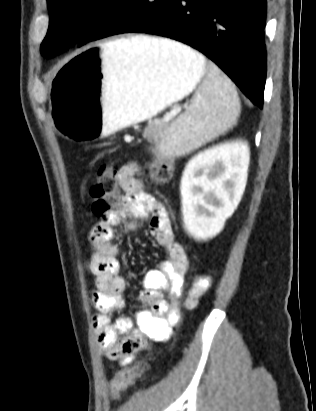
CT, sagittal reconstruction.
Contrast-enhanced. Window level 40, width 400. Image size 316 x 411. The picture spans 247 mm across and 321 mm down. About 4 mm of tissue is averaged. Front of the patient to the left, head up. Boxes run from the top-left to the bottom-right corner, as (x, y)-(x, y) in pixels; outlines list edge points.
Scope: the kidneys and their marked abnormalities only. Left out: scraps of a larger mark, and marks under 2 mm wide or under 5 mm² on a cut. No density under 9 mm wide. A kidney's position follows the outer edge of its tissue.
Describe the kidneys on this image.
Left kidney (178, 139)-(252, 242).
No focal abnormality is marked in the left kidney on this image.